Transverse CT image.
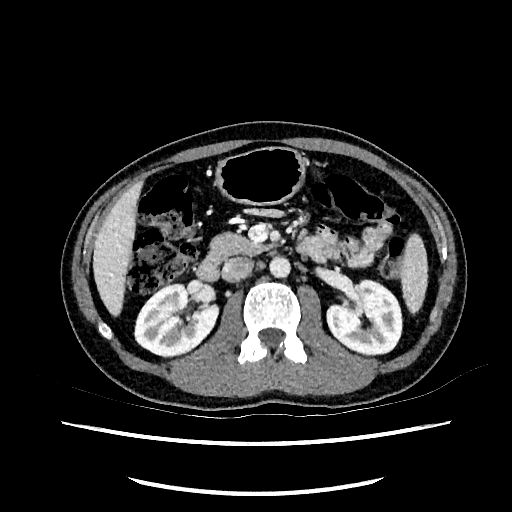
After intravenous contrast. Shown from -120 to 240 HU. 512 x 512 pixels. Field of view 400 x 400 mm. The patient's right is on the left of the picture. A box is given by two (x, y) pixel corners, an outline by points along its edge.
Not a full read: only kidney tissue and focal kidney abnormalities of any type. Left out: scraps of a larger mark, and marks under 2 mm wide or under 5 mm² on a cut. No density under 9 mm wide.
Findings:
Right kidney tissue: (132, 282)-(219, 359); the slice crosses its interpolar region. Left kidney (325, 278)-(404, 358), at the level of its interpolar region.
No lesion is recorded in either kidney on this cut.